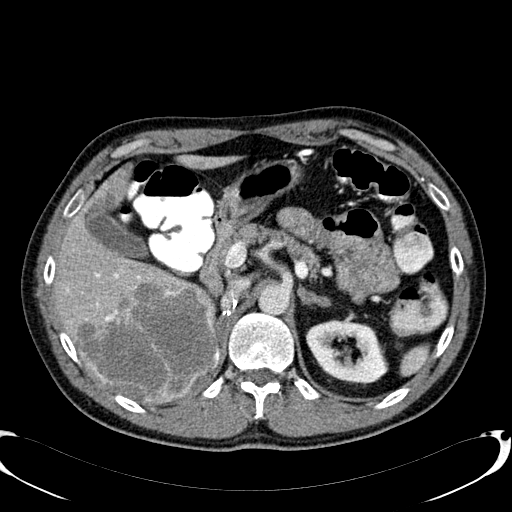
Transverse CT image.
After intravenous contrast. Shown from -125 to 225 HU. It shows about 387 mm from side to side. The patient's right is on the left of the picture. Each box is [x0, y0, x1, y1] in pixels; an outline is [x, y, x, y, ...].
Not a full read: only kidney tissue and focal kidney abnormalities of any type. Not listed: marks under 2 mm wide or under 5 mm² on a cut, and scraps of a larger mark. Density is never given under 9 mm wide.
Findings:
There is no right kidney. Left kidney [304, 319, 388, 384].
The left kidney shows no marked focal lesion here.